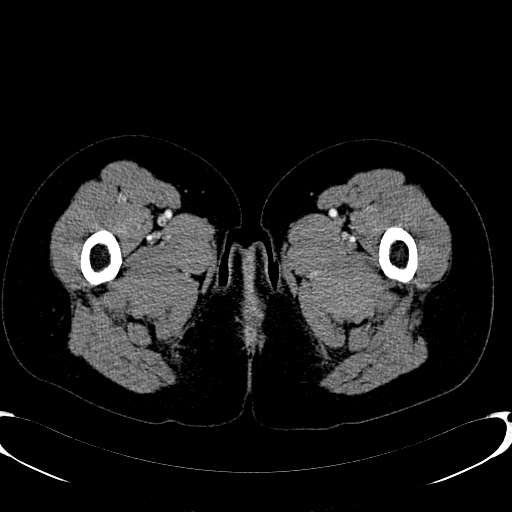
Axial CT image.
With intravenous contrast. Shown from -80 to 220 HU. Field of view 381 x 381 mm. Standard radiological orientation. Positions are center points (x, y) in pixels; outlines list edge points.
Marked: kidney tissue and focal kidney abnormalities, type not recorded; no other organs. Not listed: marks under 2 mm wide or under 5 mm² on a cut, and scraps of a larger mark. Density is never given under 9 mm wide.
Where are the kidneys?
The slice lies below the level of the kidneys, by about 26 cm; no kidney tissue is cut.
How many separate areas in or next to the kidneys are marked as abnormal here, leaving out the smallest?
None.